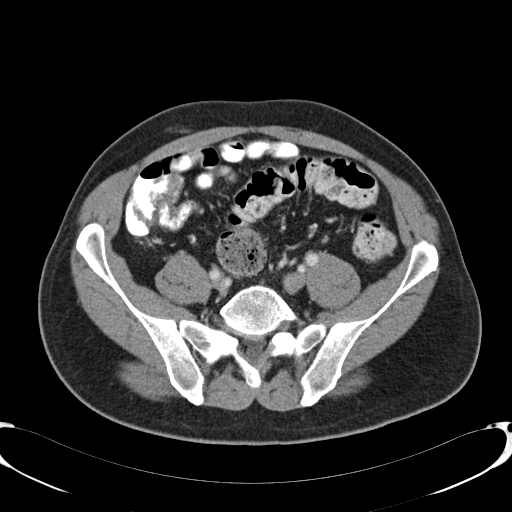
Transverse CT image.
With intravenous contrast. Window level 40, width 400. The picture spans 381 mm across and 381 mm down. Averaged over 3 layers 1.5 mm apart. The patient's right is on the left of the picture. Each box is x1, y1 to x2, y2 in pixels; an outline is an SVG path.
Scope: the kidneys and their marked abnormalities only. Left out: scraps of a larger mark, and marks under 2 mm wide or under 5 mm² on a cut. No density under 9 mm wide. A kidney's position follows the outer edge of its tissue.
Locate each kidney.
The slice lies below the level of the kidneys, by about 9 cm; no kidney tissue is cut.
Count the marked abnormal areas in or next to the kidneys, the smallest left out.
None.